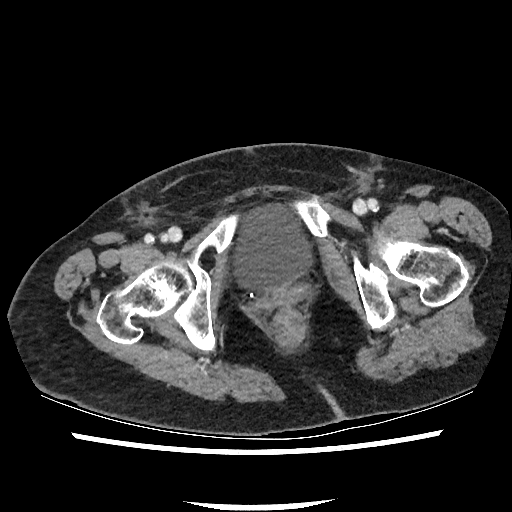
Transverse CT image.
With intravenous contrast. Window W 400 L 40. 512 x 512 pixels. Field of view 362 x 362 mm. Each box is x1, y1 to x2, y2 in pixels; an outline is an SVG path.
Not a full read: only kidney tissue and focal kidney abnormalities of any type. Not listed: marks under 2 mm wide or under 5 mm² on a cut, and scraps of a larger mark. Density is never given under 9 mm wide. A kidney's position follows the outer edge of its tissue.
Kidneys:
The slice lies below the level of the kidneys, by roughly 17 cm; no kidney tissue is cut.